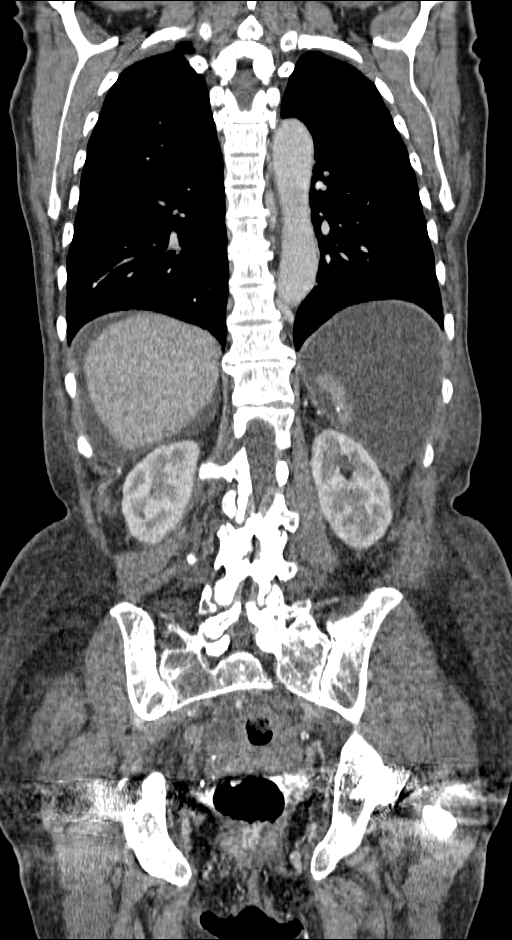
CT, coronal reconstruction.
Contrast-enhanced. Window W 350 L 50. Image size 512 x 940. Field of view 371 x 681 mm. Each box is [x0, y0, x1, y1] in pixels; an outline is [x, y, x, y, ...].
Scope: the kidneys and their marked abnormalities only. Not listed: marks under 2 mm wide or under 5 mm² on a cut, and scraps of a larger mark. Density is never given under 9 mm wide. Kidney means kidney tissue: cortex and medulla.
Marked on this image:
The right renal parenchyma is at [120, 436, 202, 548]. Left kidney tissue: [310, 429, 394, 549].
No focal abnormality is recorded in either kidney on this cut.